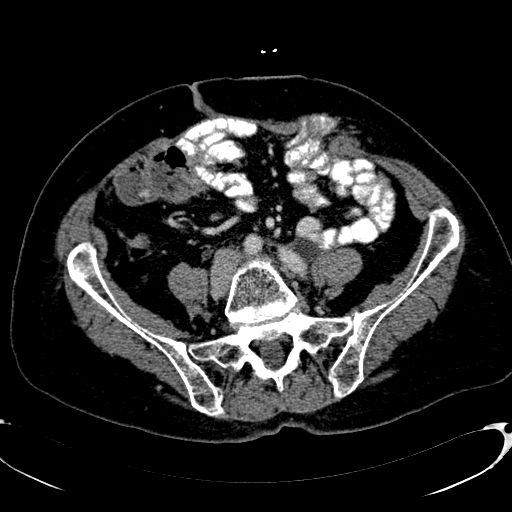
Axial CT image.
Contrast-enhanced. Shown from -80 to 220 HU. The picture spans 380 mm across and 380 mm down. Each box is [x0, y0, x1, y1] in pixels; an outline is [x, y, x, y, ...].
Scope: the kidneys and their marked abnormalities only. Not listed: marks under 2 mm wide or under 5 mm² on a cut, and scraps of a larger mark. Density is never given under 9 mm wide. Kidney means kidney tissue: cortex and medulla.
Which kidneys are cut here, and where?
This slice is less than 3 cm below the level of the kidneys and shows no kidney.
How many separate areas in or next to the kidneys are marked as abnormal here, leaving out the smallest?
None.